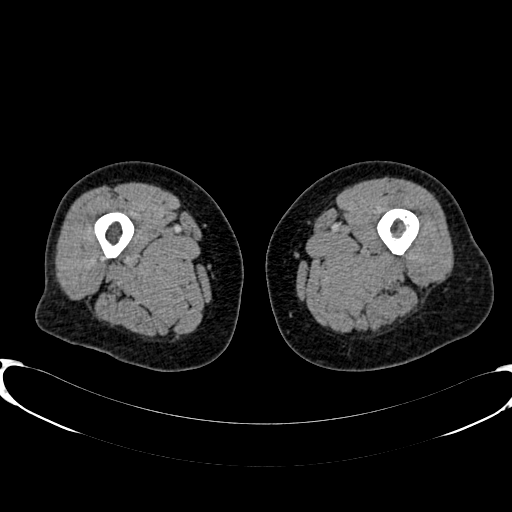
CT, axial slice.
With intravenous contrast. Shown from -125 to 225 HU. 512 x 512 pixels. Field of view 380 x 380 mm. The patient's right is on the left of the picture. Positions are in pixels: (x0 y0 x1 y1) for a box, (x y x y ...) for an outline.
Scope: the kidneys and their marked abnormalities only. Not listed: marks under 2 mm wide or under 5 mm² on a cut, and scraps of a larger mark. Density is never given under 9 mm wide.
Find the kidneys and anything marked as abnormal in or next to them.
This slice is roughly 31 cm below the level of the kidneys and shows no kidney.